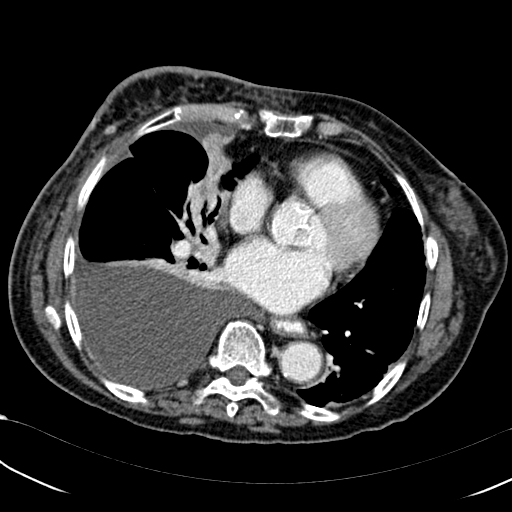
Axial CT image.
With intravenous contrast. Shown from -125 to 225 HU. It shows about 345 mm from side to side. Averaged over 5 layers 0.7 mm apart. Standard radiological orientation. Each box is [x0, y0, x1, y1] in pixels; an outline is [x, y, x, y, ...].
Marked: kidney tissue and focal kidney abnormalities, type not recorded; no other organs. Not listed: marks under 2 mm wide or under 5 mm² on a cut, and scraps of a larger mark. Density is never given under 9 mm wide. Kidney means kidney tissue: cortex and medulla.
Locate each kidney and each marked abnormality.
The slice lies above the level of the kidney, by about 9 cm; no kidney tissue is cut.